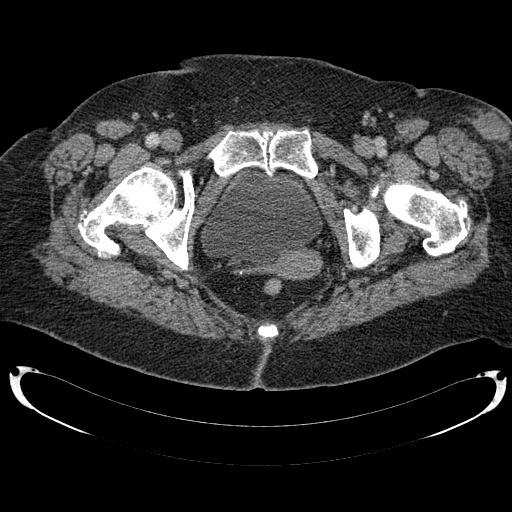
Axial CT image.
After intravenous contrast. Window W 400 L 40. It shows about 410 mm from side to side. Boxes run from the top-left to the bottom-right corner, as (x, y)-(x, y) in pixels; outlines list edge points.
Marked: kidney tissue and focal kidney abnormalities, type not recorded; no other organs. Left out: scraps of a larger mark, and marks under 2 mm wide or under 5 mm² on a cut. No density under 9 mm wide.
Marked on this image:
No kidney is on this slice, which lies roughly 17 cm below the level of the kidney.